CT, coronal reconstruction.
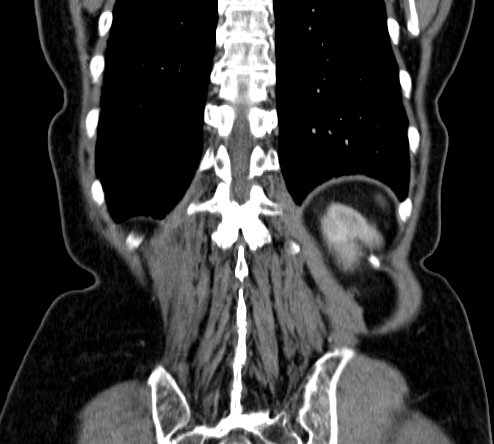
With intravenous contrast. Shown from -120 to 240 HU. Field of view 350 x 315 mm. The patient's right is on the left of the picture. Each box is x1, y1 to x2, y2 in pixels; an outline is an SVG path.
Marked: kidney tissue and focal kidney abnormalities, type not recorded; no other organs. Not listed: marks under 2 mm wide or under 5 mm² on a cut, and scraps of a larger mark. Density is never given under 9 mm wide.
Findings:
No right kidney on this image. Left kidney tissue: outline M332 203H343L359 212L367 220L368 223L376 229L382 240L381 245L367 250L360 260H357L352 265H345L337 258L328 243L322 229V220L324 214L329 205Z.
No lesion is recorded in the left kidney on this cut.